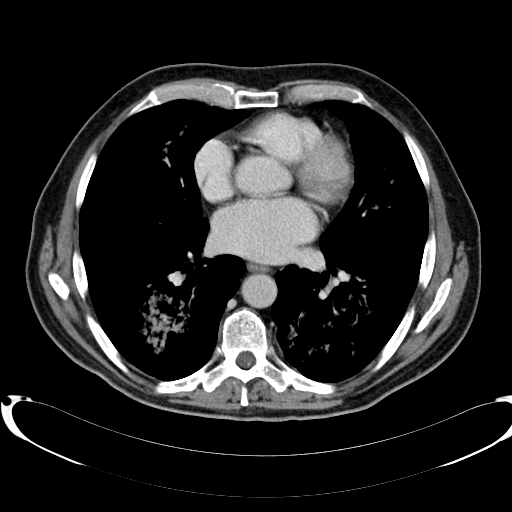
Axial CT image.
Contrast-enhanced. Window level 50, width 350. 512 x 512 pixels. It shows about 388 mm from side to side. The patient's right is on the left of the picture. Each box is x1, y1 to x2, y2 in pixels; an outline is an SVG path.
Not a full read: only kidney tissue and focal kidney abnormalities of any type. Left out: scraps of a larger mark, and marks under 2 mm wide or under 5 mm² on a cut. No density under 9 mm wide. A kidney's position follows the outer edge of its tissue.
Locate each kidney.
The slice lies above the level of the kidneys, by about 14 cm; no kidney tissue is cut.
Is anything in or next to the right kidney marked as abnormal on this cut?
No.
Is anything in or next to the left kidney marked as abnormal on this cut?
No.